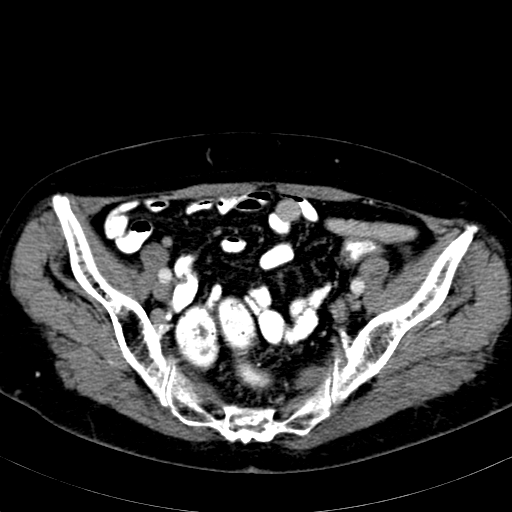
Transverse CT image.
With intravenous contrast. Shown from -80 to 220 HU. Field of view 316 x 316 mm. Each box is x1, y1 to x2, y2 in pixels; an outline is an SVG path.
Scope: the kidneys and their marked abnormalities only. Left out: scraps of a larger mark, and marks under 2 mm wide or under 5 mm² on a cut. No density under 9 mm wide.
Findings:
The slice lies below the level of the kidneys, by roughly 11 cm; no kidney tissue is cut.